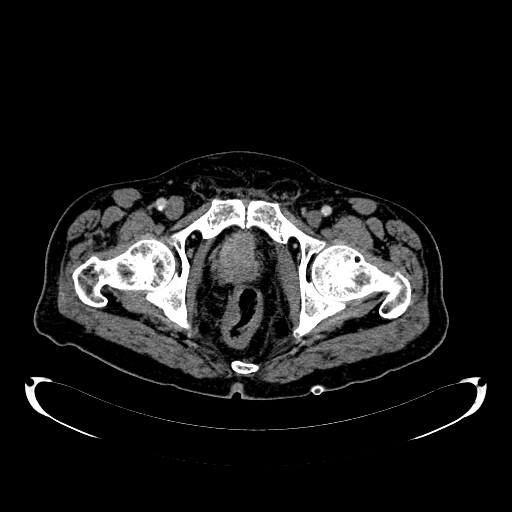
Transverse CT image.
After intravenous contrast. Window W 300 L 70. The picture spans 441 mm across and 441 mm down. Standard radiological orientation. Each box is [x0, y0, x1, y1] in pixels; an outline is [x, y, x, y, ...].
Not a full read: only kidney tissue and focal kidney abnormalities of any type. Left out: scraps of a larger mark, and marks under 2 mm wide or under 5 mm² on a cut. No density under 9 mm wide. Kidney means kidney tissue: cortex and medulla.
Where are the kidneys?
The slice lies below the level of the kidneys, by about 13 cm; no kidney tissue is cut.
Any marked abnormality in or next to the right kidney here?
No.
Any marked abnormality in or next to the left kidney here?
No.